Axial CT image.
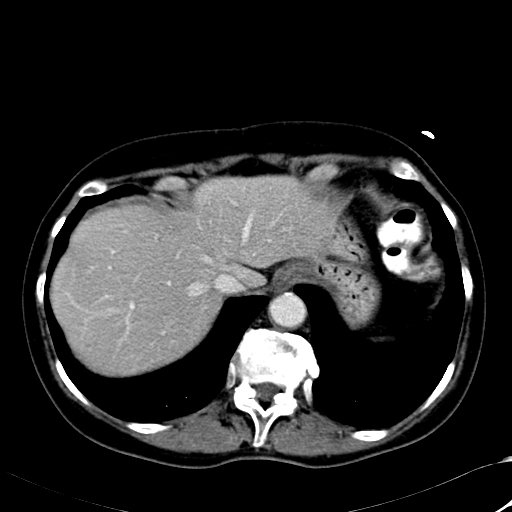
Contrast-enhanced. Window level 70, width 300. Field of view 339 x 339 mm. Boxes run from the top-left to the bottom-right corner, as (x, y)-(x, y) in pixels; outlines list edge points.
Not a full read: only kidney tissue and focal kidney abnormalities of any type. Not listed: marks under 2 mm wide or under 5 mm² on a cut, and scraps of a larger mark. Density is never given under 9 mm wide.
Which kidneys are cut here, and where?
No kidney is on this slice, which lies less than 3 cm above the level of the kidney.
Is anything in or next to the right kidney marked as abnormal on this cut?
No.
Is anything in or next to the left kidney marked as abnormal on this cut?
No.